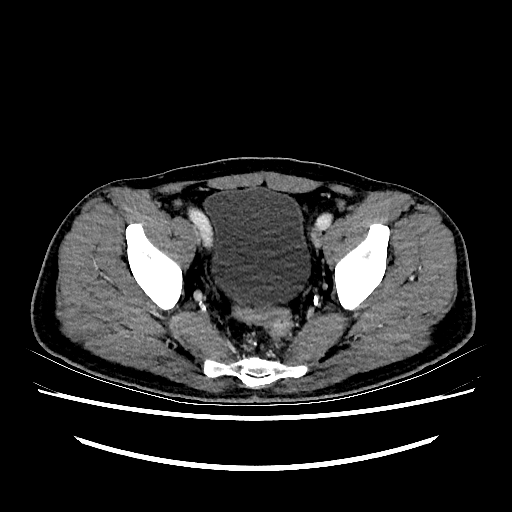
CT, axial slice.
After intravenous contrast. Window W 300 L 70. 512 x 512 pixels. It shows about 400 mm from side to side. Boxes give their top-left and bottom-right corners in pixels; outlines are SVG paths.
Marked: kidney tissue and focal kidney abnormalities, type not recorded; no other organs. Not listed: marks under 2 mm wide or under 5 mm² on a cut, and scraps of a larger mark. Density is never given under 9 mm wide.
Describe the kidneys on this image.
This slice is about 13 cm below the level of the kidneys and shows no kidney.